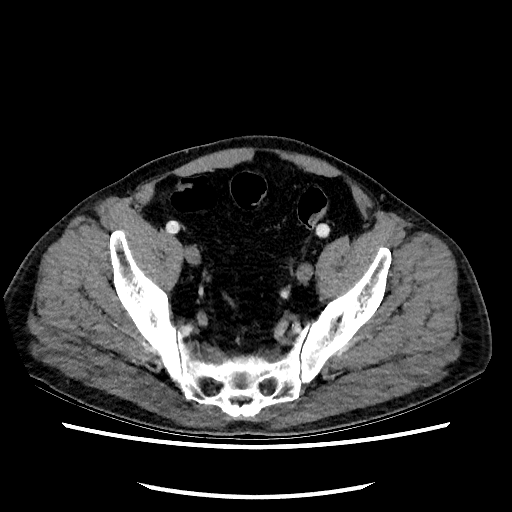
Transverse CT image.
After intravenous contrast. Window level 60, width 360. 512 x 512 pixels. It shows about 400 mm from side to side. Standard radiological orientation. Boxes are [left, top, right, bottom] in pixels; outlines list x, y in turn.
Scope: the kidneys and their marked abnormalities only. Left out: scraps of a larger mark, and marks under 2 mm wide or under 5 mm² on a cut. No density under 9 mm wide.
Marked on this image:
The slice lies below the level of the kidneys, by about 12 cm; no kidney tissue is cut.